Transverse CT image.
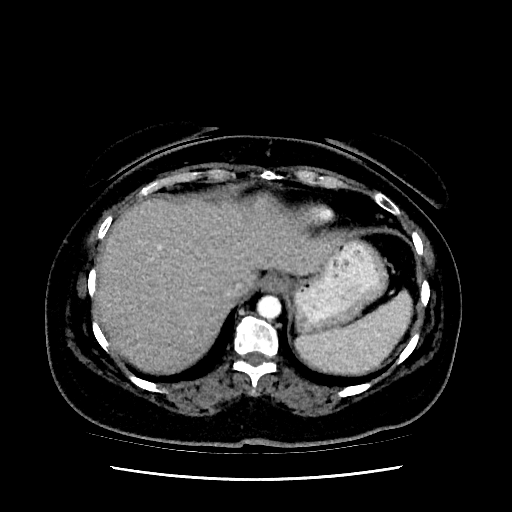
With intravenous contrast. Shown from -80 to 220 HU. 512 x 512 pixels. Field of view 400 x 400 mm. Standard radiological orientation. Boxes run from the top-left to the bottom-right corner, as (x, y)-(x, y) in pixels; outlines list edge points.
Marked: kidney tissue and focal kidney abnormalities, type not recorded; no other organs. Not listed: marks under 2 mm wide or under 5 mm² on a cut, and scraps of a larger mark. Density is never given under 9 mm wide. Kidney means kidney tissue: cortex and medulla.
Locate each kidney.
The slice lies above the level of the kidneys, by about 4 cm; no kidney tissue is cut.
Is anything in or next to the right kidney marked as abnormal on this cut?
No.
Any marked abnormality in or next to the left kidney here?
No.